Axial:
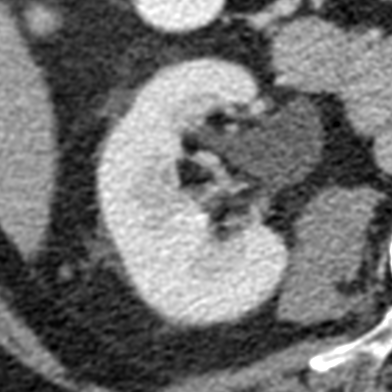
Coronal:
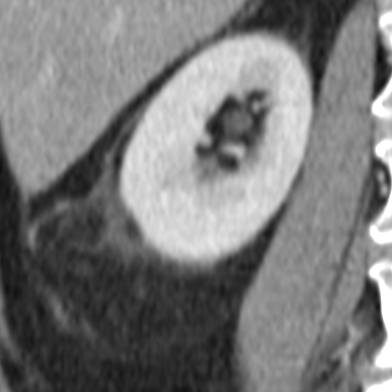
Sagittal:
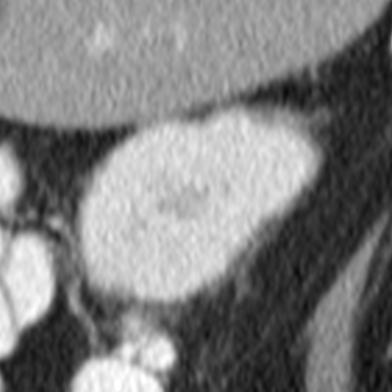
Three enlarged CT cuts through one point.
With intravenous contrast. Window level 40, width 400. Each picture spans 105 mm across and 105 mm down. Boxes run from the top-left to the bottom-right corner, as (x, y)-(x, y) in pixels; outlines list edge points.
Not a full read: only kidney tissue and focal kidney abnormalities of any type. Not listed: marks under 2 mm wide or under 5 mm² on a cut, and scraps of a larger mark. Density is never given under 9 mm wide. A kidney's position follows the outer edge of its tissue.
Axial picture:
Right kidney tissue: outline (191, 58) (219, 58) (222, 63) (247, 69) (248, 75) (253, 78) (256, 86) (256, 99) (253, 105) (216, 106) (181, 141) (181, 155) (178, 159) (178, 180) (188, 194) (200, 200) (203, 213) (209, 218) (209, 234) (214, 242) (229, 239) (238, 228) (243, 228) (246, 225) (264, 225) (270, 234) (278, 239) (281, 248) (281, 272) (276, 285) (270, 289) (264, 303) (247, 309) (244, 314) (238, 315) (233, 320) (171, 320) (162, 314) (160, 309) (148, 303) (148, 300) (137, 292) (134, 278) (128, 274) (128, 266) (122, 251) (112, 236) (98, 197) (98, 167) (103, 162) (103, 151) (106, 148) (106, 143) (111, 140) (117, 123) (121, 122) (126, 111) (133, 107) (134, 98) (151, 78) (159, 75) (163, 69) (188, 63).
The right kidney shows no marked abnormality here.
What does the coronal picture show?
Right kidney tissue: outline (241, 34) (277, 36) (295, 48) (306, 66) (312, 97) (312, 116) (306, 145) (294, 177) (257, 233) (242, 248) (223, 259) (211, 263) (190, 263) (179, 260) (151, 242) (145, 229) (124, 201) (122, 193) (123, 163) (138, 126) (159, 92) (165, 89) (169, 82) (194, 57) (228, 36).
No abnormality is recorded in the right kidney on this cut.
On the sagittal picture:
Right kidney tissue: outline (219, 113) (245, 113) (258, 122) (291, 123) (304, 136) (315, 154) (315, 166) (310, 178) (281, 212) (268, 216) (253, 228) (232, 251) (225, 267) (204, 280) (189, 297) (176, 300) (145, 300) (109, 294) (122, 293) (126, 290) (104, 287) (93, 277) (85, 262) (79, 239) (81, 209) (99, 171) (117, 149) (143, 129) (156, 124) (202, 122).
No focal abnormality is marked in the right kidney on this image.